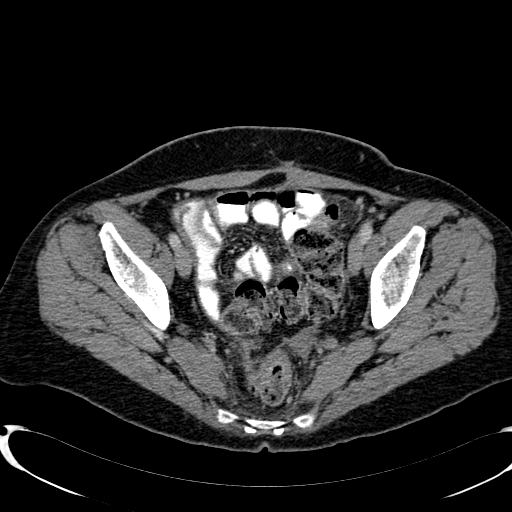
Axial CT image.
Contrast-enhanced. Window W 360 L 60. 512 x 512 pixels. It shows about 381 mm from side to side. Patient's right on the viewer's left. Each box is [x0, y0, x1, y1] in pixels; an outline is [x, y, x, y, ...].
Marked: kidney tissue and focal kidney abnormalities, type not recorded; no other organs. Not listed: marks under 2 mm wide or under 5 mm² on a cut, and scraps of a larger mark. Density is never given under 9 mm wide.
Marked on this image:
No kidney is on this slice, which lies about 11 cm below the level of the kidneys.